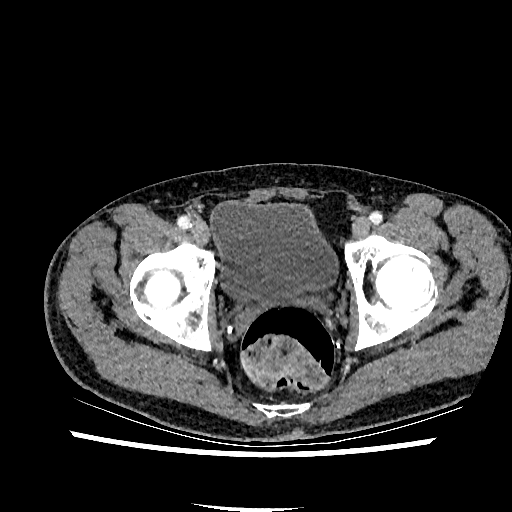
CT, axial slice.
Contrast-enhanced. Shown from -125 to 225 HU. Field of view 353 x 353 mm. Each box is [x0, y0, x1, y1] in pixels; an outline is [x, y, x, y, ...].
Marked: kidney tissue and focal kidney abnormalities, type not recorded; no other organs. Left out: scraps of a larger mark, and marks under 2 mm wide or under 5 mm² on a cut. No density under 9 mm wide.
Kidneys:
This slice is about 17 cm below the level of the kidneys and shows no kidney.